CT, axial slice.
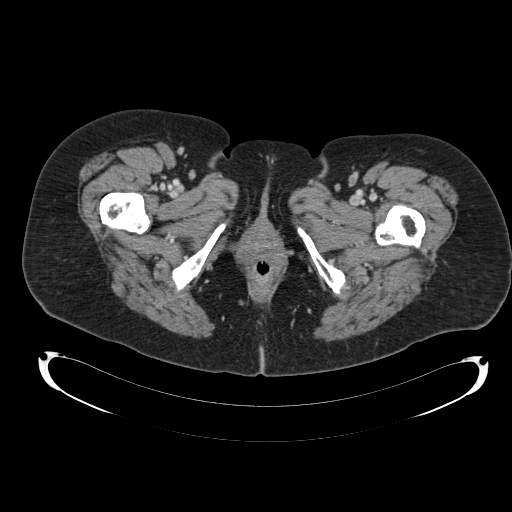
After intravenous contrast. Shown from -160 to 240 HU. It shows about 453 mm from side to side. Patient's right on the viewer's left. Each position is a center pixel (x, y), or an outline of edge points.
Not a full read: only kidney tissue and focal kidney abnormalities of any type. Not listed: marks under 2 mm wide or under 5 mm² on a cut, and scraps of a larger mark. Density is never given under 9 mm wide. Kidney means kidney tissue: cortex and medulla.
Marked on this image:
No kidney is on this slice, which lies about 21 cm below the level of the kidneys.